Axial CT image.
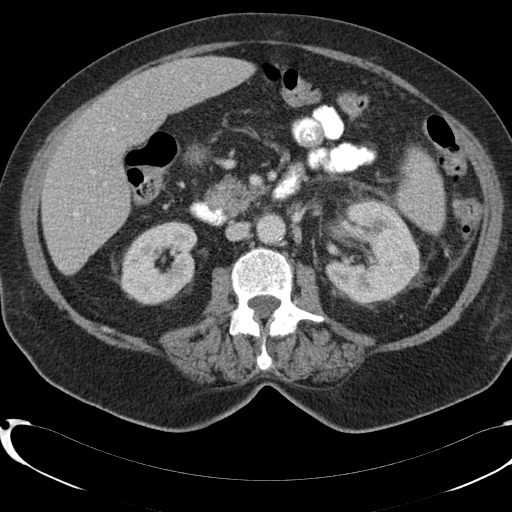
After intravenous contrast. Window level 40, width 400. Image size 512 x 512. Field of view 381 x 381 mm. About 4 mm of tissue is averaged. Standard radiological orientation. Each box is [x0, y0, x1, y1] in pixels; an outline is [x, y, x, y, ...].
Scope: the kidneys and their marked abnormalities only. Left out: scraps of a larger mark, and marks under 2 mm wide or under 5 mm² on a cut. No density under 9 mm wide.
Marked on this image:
Right kidney tissue: outline [172, 222, 188, 224, 195, 231, 197, 236, 197, 243, 189, 252, 192, 258, 194, 259, 194, 277, 171, 300, 160, 302, 159, 304, 145, 304, 144, 302, 138, 301, 136, 298, 130, 297, 122, 288, 122, 267, 124, 266, 122, 263, 124, 262, 125, 253, 132, 245, 132, 243, 145, 231, 150, 230, 153, 227, 159, 226, 160, 224]. Left kidney tissue: outline [371, 202, 382, 203, 385, 206, 392, 208, 409, 228, 411, 236, 413, 237, 413, 240, 417, 245, 419, 251, 419, 270, 413, 280, 410, 282, 410, 284, 402, 292, 397, 294, 390, 300, 372, 302, 371, 304, 359, 304, 358, 302, 353, 301, 351, 298, 349, 298, 346, 294, 341, 293, 333, 285, 333, 283, 329, 280, 327, 274, 327, 266, 332, 261, 345, 262, 349, 265, 359, 266, 362, 269, 367, 270, 373, 269, 375, 266, 378, 265, 378, 259, 376, 258, 374, 252, 372, 251, 371, 244, 368, 241, 375, 242, 378, 240, 378, 238, 375, 235, 372, 235, 367, 229, 370, 227, 369, 227, 359, 226, 358, 224, 348, 218, 349, 207, 355, 206, 356, 204].
No focal abnormality is marked in either kidney on this image.